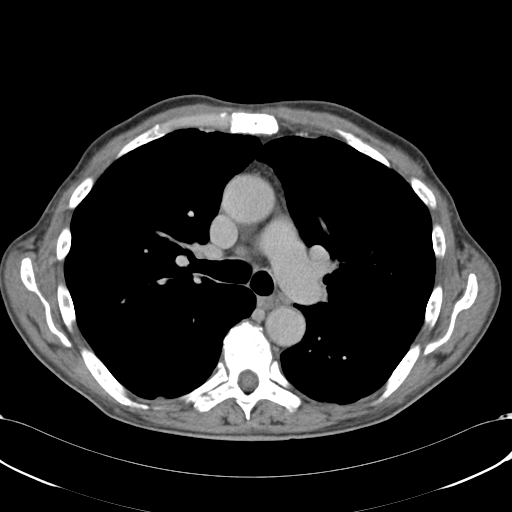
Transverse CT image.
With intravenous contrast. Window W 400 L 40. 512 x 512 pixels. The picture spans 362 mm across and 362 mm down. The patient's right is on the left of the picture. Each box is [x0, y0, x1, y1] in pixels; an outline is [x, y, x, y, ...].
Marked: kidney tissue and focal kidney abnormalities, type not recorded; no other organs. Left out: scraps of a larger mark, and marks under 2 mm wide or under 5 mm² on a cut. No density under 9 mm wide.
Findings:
The slice lies above the level of the kidneys, by roughly 17 cm; no kidney tissue is cut.